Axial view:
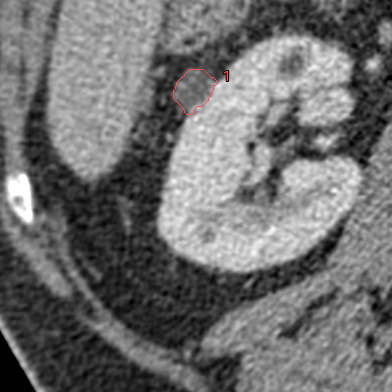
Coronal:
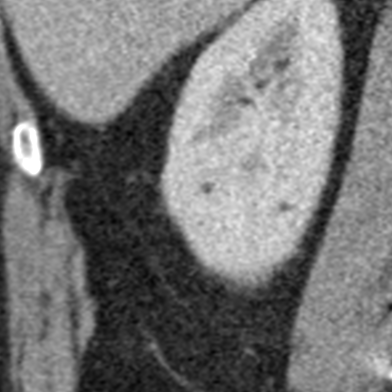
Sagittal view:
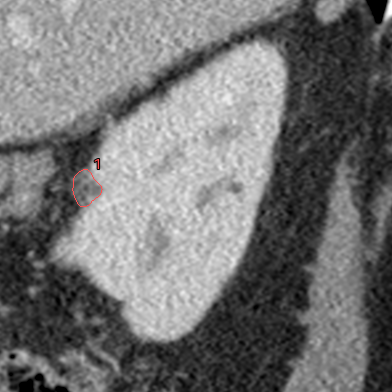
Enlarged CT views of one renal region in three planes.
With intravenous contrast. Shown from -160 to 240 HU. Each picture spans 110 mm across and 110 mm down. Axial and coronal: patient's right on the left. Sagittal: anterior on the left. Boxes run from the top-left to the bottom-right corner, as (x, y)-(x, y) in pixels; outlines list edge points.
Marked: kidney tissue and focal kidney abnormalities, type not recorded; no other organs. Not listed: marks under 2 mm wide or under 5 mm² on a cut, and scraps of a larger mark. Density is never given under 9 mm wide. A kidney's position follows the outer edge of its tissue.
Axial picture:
Right kidney tissue: outline (276, 34) (312, 34) (311, 37) (314, 41) (328, 39) (347, 58) (350, 72) (342, 81) (331, 87) (324, 84) (301, 84) (286, 89) (261, 116) (256, 116) (247, 125) (247, 133) (242, 145) (247, 154) (247, 165) (236, 192) (236, 210) (247, 217) (254, 217) (267, 211) (274, 211) (281, 196) (279, 187) (281, 175) (290, 166) (309, 164) (322, 158) (338, 158) (340, 156) (355, 161) (366, 173) (366, 189) (339, 222) (312, 249) (278, 267) (257, 272) (231, 272) (218, 267) (205, 267) (192, 262) (184, 254) (173, 251) (168, 244) (165, 245) (159, 234) (157, 227) (159, 212) (162, 207) (164, 186) (167, 183) (172, 157) (186, 124) (191, 119) (194, 111) (207, 100) (215, 84) (231, 69) (234, 63); the slice crosses its mid portion.
1. The right kidney has a lesion of 13 x 10 mm, anterolateral part, attenuation near 10 HU, close to water in density.
Marked but not outlined on the picture:
Lesion of the right kidney, at (197, 226)-(219, 245); smaller than 5 mm in this plane.
Right renal lesion, at (276, 46)-(307, 81); only its edge is cut here.
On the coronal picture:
Right kidney (157, 0)-(346, 284).
[{"finding": "lesion", "kidney": "right", "notes": "under 5 mm on this cut", "location": "(201, 180)-(215, 195)"}]
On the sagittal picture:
Right kidney tissue: outline (245, 40) (266, 42) (284, 69) (286, 78) (286, 103) (273, 142) (272, 165) (264, 201) (251, 233) (241, 250) (237, 265) (195, 327) (176, 336) (148, 337) (136, 335) (127, 329) (111, 293) (92, 277) (80, 259) (67, 255) (58, 248) (67, 233) (83, 219) (85, 206) (100, 190) (90, 177) (90, 164) (110, 135) (146, 103) (203, 76) (216, 66) (237, 43).
1. 10 x 8 mm lesion of the right kidney, anterior mid portion.
Marked but not outlined on the picture:
Lesion of the right kidney, at (226, 179)-(244, 196); under 5 mm on this cut.
Axial (197, 226)-(219, 245), coronal (201, 180)-(215, 195) and sagittal (226, 179)-(244, 196) show the same lesion: right kidney, posterolateral mid portion, under 5 mm on the axial cut.